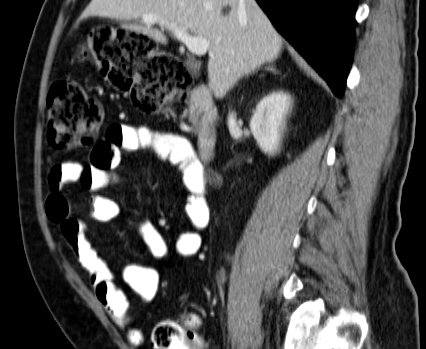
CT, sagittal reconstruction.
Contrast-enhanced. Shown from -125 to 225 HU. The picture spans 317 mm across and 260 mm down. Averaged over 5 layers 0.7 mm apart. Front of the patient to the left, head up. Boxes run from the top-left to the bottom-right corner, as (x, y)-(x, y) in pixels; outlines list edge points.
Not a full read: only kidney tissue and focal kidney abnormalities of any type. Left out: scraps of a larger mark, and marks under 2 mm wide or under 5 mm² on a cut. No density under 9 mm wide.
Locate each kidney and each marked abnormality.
The right renal parenchyma is at (248, 89)-(295, 156).
The right kidney shows no marked focal abnormality here.